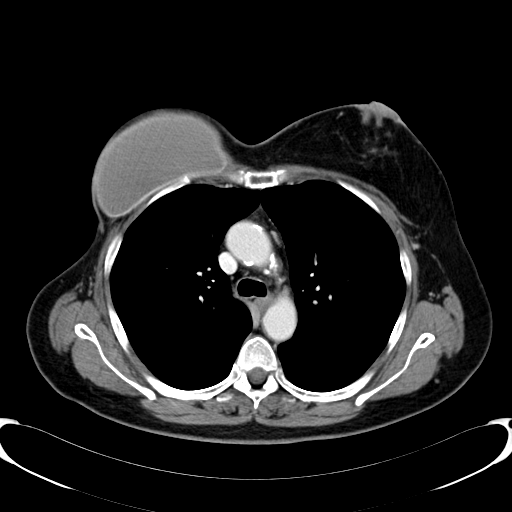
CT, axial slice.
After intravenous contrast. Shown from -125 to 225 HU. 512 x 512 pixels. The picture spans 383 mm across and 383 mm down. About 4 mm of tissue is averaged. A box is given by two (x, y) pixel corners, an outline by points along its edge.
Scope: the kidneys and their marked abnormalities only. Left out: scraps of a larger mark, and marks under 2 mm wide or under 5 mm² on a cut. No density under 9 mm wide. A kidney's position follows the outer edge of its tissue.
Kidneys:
The slice lies above the level of the kidneys, by about 18 cm; no kidney tissue is cut.